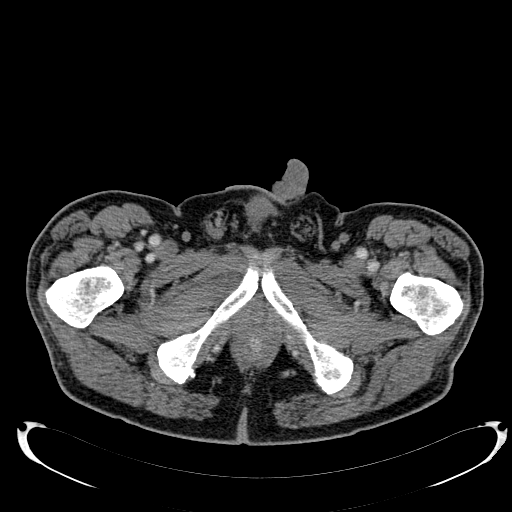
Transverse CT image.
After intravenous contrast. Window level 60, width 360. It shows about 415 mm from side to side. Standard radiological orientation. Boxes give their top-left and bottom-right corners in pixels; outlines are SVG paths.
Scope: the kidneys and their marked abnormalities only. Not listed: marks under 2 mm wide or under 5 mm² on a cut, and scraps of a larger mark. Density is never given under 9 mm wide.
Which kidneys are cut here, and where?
No kidney is on this slice, which lies roughly 21 cm below the level of the kidneys.
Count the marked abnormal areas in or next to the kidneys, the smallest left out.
None.